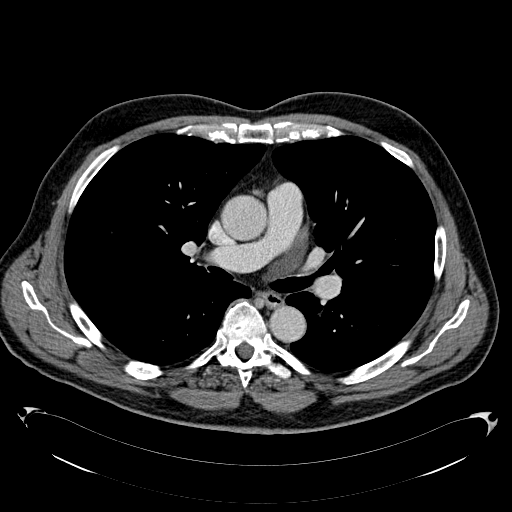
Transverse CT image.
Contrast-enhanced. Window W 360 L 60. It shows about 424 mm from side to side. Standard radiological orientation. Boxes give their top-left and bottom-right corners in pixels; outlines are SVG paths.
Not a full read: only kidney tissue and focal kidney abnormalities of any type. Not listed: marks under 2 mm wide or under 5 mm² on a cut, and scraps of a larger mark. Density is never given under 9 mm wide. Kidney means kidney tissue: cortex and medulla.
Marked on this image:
The slice lies above the level of the kidney, by about 15 cm; no kidney tissue is cut.